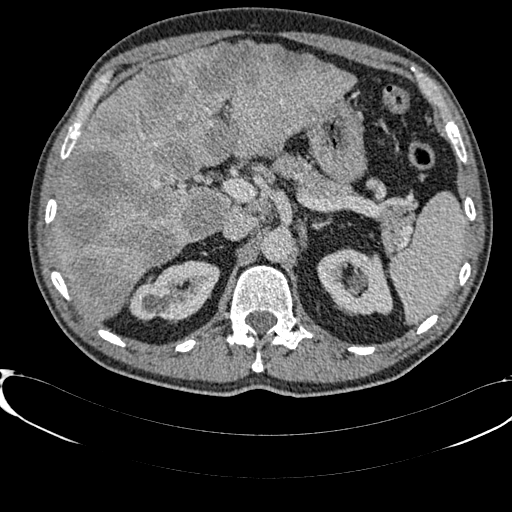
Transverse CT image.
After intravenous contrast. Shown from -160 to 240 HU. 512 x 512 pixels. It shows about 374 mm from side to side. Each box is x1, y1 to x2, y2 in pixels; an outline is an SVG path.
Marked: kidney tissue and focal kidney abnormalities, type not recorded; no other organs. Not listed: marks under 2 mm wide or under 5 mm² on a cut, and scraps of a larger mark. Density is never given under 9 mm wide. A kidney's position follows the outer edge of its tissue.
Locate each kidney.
Right kidney tissue: x1=129 y1=259 x2=222 y2=322; the slice crosses its upper third. Left kidney tissue: x1=315 y1=247 x2=394 y2=317; the slice crosses its upper third.
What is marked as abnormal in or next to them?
21 x 14 mm abnormality of the right kidney, posterolateral part, at x1=141 y1=293 x2=172 y2=314; about 20 HU inside, hypodense to the adjacent parenchyma (115 HU).
No focal abnormality is marked in the left kidney on this image.